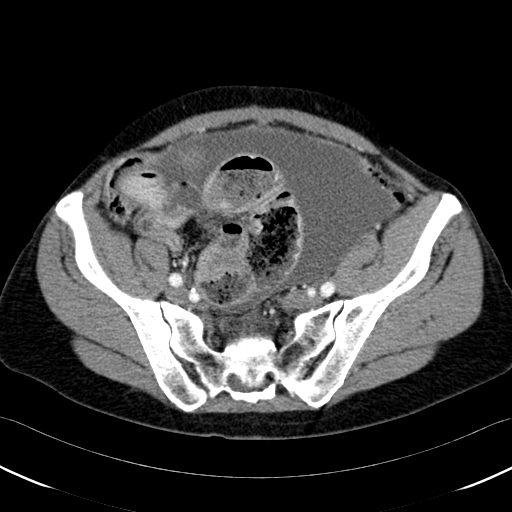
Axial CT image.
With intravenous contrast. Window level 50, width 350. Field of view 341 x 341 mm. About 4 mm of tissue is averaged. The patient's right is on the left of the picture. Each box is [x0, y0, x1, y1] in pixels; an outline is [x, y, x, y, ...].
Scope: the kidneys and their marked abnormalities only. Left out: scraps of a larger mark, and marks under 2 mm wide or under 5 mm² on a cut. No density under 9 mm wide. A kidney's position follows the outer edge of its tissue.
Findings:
No kidney is on this slice, which lies about 11 cm below the level of the kidneys.